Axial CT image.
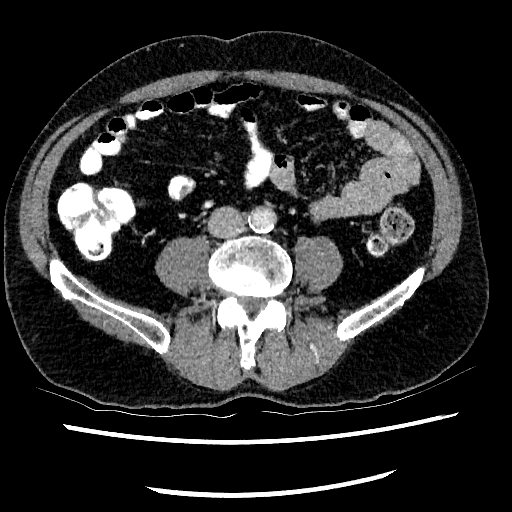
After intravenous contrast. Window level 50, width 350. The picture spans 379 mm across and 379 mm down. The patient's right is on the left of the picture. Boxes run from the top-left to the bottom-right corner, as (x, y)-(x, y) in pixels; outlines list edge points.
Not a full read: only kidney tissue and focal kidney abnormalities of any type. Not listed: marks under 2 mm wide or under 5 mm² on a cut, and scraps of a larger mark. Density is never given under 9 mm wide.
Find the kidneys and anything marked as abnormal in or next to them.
No kidney is on this slice, which lies about 4 cm below the level of the kidneys.